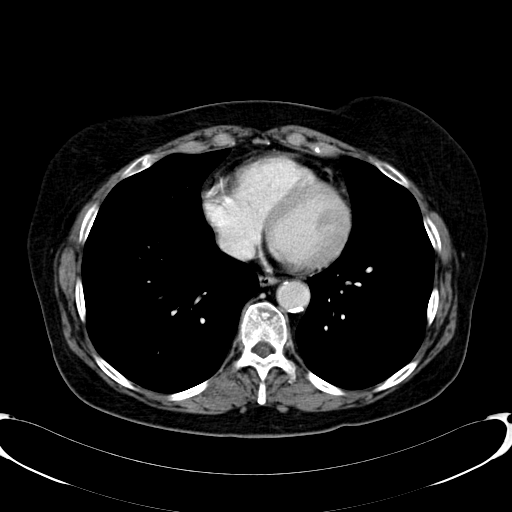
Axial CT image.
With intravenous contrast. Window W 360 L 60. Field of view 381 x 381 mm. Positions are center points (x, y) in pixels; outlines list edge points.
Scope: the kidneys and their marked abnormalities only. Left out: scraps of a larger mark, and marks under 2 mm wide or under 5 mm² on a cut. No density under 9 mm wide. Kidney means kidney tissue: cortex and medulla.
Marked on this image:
This slice is roughly 7 cm above the level of the kidney and shows no kidney.